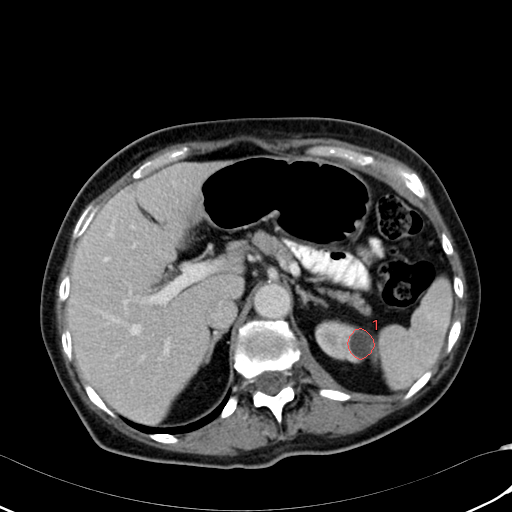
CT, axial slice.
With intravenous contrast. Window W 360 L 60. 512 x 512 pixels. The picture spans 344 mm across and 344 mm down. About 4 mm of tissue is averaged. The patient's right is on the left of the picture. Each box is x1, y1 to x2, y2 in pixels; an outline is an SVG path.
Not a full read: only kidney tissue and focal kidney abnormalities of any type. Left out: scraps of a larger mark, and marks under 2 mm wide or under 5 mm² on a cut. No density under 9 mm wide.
No right kidney on this image. Left kidney tissue: outline M326 321H338L339 323L347 324L348 326L354 327L356 331L351 337L349 344L352 352L356 356L362 358V361L350 362L348 360L343 359H335L334 357L329 356L321 350L319 343L317 342L316 330L321 323H325Z, at the level of its upper pole.
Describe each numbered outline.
1. Focal abnormality of the left kidney, lateral part, 18 x 16 mm, average density 0 HU, near water density, darker than the nearby kidney tissue (about 115 HU).